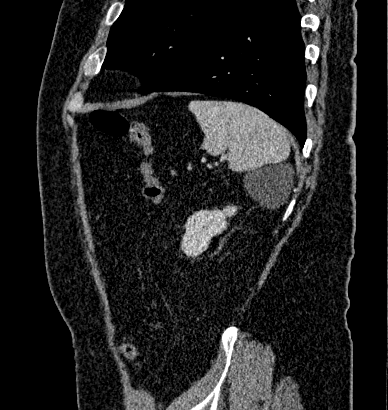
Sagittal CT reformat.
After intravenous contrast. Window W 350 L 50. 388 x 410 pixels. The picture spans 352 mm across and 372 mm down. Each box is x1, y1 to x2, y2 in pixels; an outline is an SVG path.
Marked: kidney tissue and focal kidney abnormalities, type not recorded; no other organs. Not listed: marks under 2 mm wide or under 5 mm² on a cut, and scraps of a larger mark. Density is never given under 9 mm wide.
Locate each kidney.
Left kidney x1=179 y1=203 x2=241 y2=258.
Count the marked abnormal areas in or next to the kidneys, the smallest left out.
One.
- 4.7 x 4.2 cm focal lesion of the left kidney, outline M278 162H286L293 167V185L289 191V195L286 199V202L279 208L270 209L262 207L260 203L252 196H250V194L246 190L245 176L250 169Z; separate from the kidney tissue on this cut, joined to it elsewhere; attenuation near 0 HU, near water density.